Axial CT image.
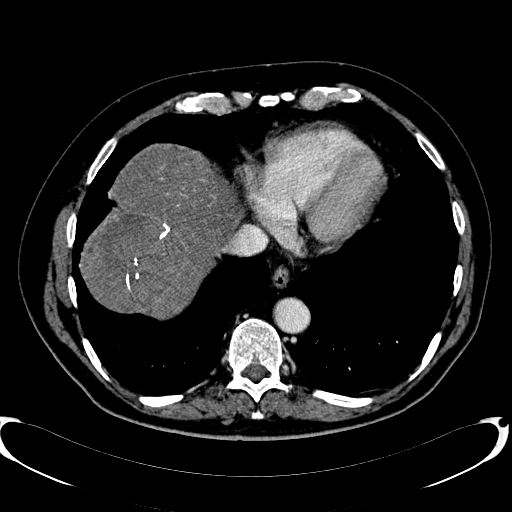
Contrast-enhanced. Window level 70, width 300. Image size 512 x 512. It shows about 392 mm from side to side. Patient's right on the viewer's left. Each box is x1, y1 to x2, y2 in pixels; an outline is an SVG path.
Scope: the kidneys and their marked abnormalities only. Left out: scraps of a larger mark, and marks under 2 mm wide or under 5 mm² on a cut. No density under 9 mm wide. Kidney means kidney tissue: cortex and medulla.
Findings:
This slice is about 6 cm above the level of the kidneys and shows no kidney.